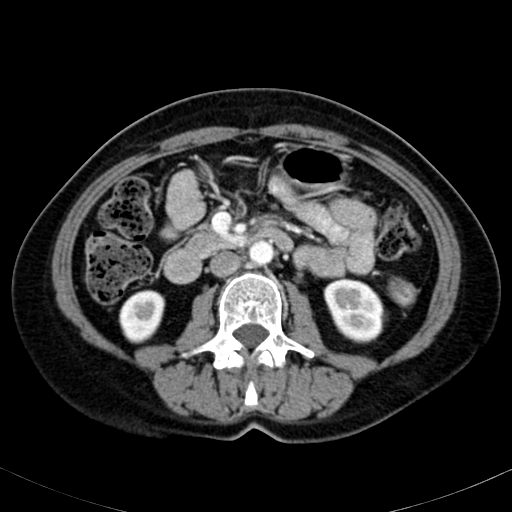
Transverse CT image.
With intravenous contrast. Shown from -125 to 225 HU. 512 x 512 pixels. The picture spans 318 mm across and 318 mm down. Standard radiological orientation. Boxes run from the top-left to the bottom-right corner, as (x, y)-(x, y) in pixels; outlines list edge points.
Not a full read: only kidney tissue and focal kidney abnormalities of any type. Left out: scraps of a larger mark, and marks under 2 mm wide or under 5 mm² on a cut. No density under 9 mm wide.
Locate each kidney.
Right kidney tissue: (118, 289)-(167, 344), at the level of its lower pole. Left kidney (323, 277)-(385, 343); the slice crosses its lower pole.
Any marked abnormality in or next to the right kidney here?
No. No lesion is recorded in the right kidney on this cut.
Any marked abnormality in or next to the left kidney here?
No. No lesion is recorded in the left kidney on this cut.